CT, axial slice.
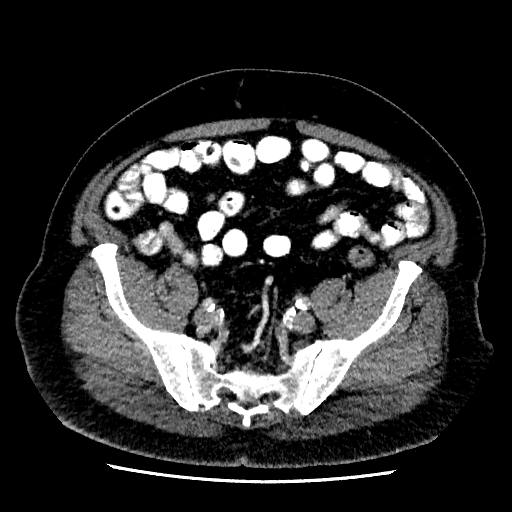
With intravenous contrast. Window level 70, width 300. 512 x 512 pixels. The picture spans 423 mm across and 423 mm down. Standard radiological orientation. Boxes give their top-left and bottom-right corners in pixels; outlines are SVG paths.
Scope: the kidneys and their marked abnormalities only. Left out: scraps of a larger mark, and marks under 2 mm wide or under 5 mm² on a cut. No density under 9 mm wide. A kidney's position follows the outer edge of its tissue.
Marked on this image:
No kidney is on this slice, which lies roughly 6 cm below the level of the kidneys.